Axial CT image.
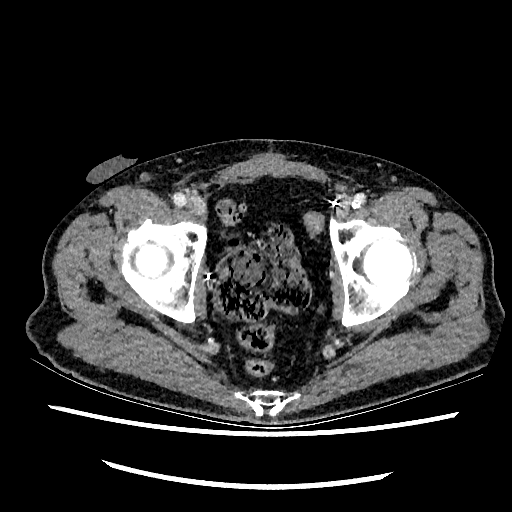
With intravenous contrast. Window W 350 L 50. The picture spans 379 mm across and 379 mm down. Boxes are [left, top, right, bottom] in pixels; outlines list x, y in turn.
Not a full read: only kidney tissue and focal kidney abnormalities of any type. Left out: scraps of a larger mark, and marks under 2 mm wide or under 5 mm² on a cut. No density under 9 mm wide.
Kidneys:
This slice is roughly 16 cm below the level of the kidneys and shows no kidney.